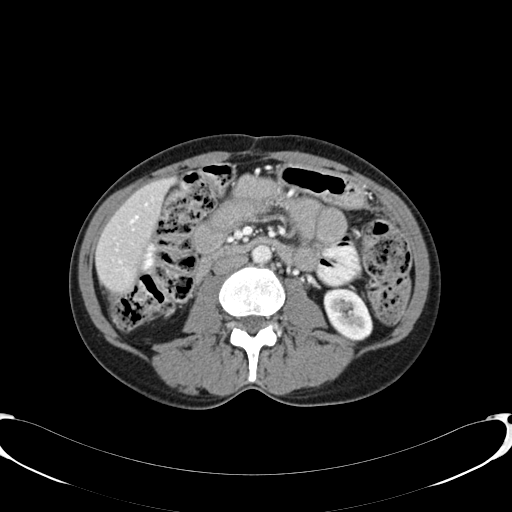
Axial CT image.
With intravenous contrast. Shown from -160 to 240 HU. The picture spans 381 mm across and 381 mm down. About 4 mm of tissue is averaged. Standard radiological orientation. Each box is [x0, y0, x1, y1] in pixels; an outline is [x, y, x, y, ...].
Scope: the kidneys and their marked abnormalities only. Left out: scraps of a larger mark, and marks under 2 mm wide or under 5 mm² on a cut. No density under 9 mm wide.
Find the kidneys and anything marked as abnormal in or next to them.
The right kidney ends at about this level. The left renal parenchyma is at [322, 287, 374, 343], at the level of its lower pole.
No abnormality is recorded in the left kidney on this cut.